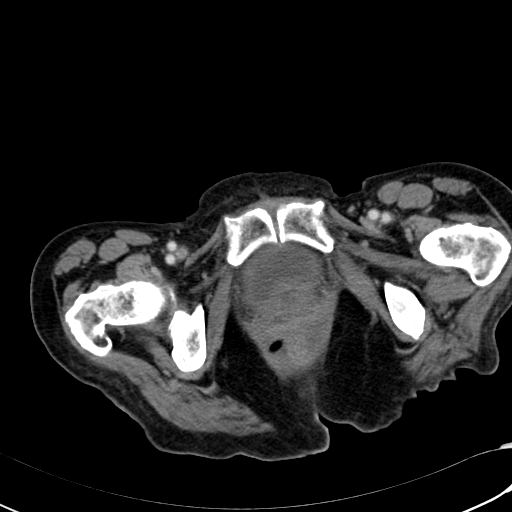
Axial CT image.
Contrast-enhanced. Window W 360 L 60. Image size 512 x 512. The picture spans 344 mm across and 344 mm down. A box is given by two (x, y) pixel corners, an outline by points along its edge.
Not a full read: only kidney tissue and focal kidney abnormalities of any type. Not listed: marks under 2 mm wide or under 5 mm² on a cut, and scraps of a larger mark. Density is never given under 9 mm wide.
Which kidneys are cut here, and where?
This slice is about 19 cm below the level of the kidneys and shows no kidney.
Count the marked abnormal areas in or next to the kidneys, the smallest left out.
None.